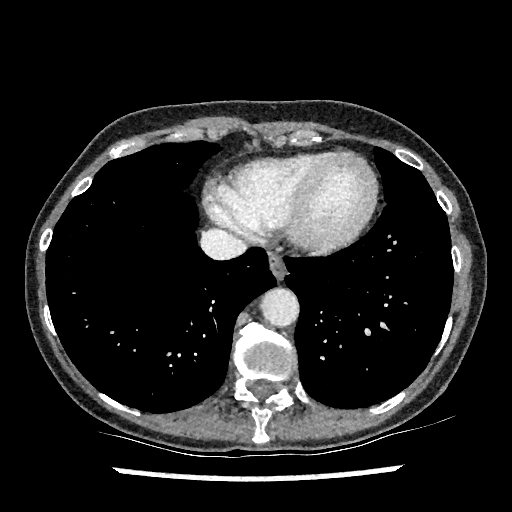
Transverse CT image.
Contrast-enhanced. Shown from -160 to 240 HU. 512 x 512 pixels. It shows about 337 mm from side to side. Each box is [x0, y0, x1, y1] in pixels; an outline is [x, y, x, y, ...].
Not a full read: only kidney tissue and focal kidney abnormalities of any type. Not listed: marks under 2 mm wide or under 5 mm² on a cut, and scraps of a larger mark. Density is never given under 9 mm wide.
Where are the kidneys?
This slice is roughly 4 cm above the level of the kidneys and shows no kidney.
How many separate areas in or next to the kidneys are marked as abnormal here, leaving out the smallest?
None.